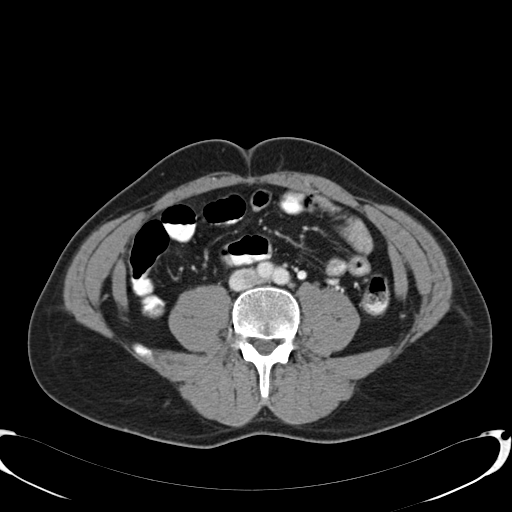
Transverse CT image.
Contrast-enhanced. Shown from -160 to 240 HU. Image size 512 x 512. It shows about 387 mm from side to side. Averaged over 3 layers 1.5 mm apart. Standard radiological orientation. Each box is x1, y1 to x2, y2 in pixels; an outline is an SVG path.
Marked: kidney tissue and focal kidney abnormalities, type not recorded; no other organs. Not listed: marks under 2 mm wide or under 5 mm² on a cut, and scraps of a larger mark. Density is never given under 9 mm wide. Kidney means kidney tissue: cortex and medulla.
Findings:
The slice lies below the level of the kidney, by roughly 6 cm; no kidney tissue is cut.